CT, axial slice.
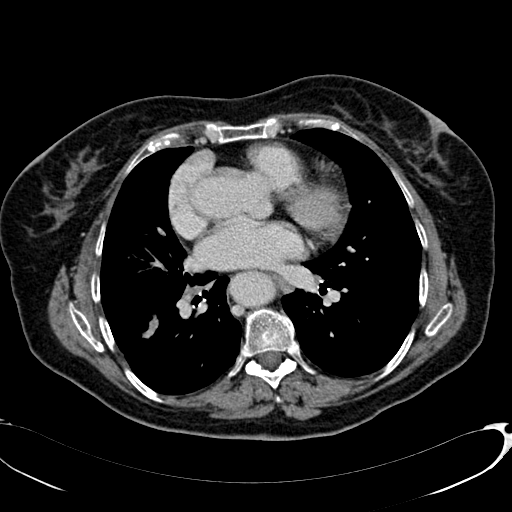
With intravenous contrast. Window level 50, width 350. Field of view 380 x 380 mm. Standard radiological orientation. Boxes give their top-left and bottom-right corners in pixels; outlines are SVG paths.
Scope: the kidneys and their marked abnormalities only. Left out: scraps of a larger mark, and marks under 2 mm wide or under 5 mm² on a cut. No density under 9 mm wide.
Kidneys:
This slice is about 12 cm above the level of the kidneys and shows no kidney.